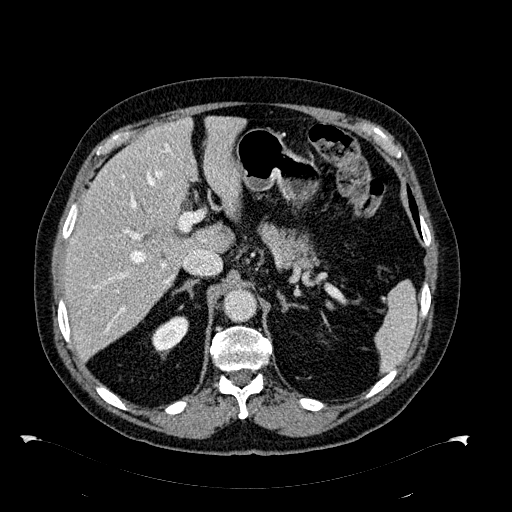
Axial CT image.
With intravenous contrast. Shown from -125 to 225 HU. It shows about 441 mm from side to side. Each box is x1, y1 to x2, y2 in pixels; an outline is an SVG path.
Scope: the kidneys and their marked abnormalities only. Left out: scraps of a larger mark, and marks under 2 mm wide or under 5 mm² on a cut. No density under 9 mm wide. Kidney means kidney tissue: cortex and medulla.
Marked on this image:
Right kidney tissue: outline M175 317H186L188 320V329L185 336L181 339L178 344L170 349H167L166 351H158L154 347L152 342L153 333L156 331L159 326L169 322L171 319Z, cut through its upper third. Left kidney x1=318 y1=336 x2=328 y2=346.
No focal abnormality is marked in either kidney on this image.